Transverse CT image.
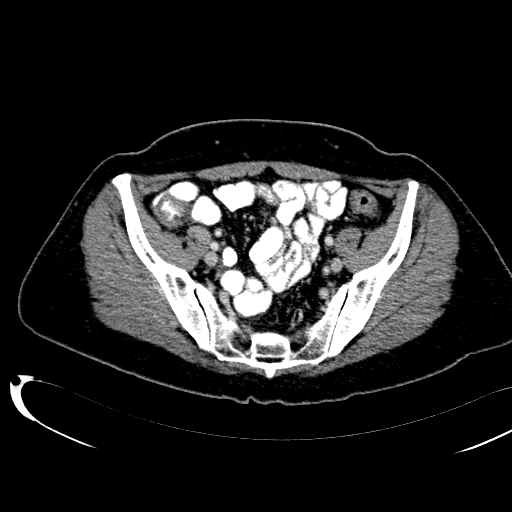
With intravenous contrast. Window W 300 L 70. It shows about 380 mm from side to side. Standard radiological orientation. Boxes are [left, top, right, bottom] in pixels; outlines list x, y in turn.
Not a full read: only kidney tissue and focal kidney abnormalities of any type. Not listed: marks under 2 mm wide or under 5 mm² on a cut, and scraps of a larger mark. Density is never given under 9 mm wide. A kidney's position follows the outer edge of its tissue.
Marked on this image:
The slice lies below the level of the kidneys, by about 10 cm; no kidney tissue is cut.